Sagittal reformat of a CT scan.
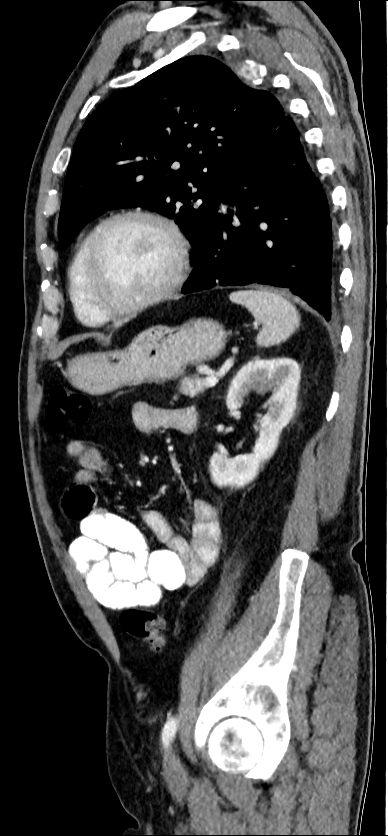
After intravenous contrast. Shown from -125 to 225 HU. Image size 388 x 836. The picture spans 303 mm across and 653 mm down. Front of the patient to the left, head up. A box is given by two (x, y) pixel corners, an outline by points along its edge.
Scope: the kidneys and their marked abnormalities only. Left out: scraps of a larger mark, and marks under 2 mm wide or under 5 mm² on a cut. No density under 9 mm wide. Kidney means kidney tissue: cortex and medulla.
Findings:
Left kidney tissue: outline (272, 358) (293, 359) (301, 368) (301, 379) (299, 381) (297, 406) (293, 418) (282, 431) (279, 438) (278, 446) (274, 453) (262, 465) (257, 476) (251, 482) (246, 486) (240, 488) (228, 486) (219, 487) (212, 481) (209, 470) (211, 457) (216, 452) (222, 452) (227, 457) (230, 458) (234, 458) (238, 455) (251, 452) (260, 433) (261, 419) (263, 415) (267, 412) (268, 402) (272, 396) (272, 392) (270, 390) (262, 387) (259, 392) (252, 391) (244, 399) (243, 405) (239, 410) (229, 410) (226, 406) (226, 396) (230, 384) (235, 375) (238, 373) (238, 371) (250, 360).
No abnormality is recorded in the left kidney on this cut.